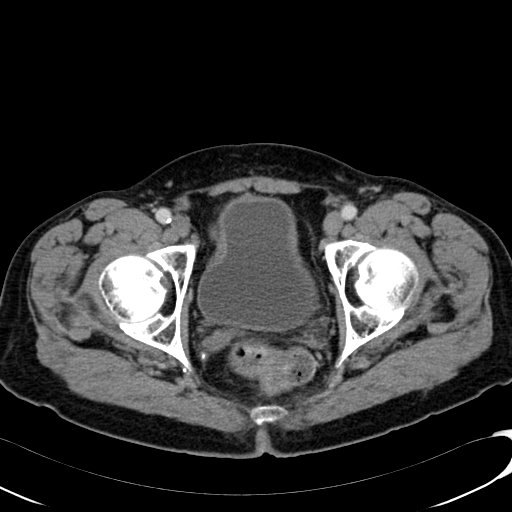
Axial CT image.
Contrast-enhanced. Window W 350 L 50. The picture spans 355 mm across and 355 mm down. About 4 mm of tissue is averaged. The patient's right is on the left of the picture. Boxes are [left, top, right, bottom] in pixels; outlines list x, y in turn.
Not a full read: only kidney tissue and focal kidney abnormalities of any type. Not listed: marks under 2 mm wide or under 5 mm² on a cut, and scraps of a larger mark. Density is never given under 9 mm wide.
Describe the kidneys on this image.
This slice is roughly 15 cm below the level of the kidneys and shows no kidney.